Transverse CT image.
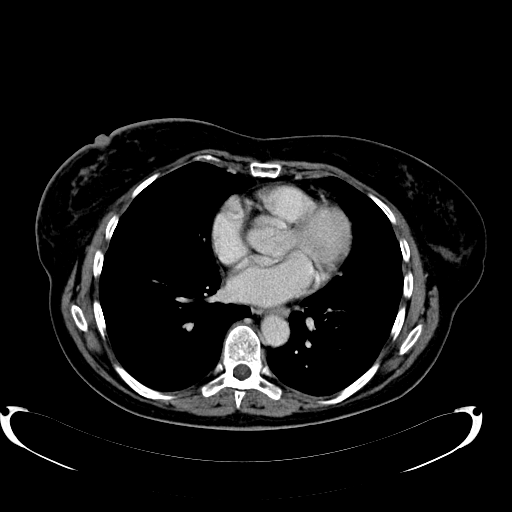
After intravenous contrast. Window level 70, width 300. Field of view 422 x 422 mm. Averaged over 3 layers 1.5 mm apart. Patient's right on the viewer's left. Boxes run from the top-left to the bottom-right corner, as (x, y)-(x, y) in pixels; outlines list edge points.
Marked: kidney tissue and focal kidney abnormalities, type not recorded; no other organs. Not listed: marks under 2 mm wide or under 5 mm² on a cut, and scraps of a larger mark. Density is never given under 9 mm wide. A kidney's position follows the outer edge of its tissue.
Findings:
The slice lies above the level of the kidneys, by about 9 cm; no kidney tissue is cut.